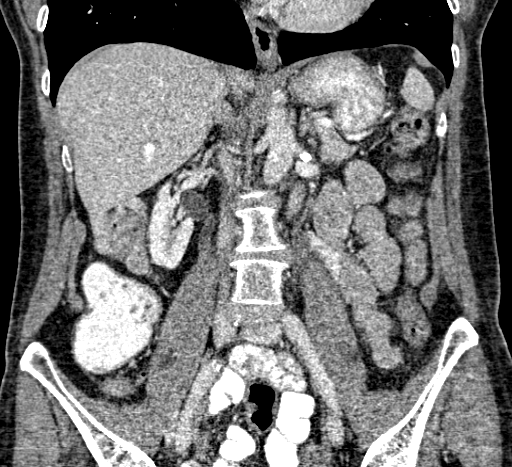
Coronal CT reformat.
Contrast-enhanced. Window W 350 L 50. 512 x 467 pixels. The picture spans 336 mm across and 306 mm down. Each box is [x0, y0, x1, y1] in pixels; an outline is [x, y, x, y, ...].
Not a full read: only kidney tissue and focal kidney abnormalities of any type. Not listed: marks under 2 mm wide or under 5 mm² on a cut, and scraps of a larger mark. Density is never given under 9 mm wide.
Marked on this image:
Right kidney tissue: in two parts, outline [167, 182, 170, 182, 171, 184, 170, 194, 176, 199, 176, 208, 174, 212, 175, 220, 173, 223, 173, 227, 179, 227, 186, 218, 192, 218, 194, 223, 185, 254, 180, 263, 173, 269, 163, 269, 153, 262, 149, 236, 150, 215, 153, 204] and [184, 165, 208, 185]. No left kidney on this image.
No focal abnormality is marked in the right kidney on this image.